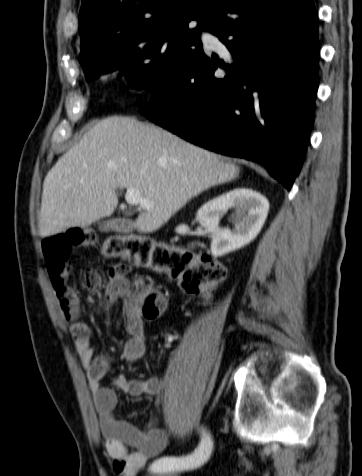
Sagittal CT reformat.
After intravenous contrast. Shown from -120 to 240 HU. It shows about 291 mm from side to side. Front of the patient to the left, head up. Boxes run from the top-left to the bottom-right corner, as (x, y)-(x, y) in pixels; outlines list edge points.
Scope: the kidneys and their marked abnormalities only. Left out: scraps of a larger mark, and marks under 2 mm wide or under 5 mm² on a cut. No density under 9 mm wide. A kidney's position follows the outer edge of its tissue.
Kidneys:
The right renal parenchyma is at (195, 187)-(271, 258).
No focal abnormality is marked in the right kidney on this image.